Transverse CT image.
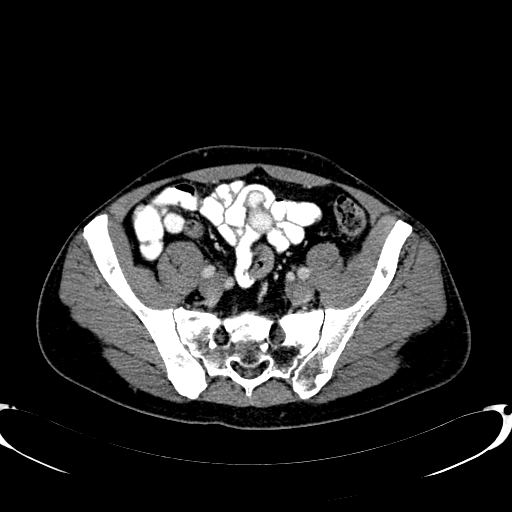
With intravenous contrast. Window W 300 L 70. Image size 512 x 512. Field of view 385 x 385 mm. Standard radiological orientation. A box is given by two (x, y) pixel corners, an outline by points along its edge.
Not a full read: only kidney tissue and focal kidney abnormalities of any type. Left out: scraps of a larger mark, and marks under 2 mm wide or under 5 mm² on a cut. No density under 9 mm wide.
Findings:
The slice lies below the level of the kidneys, by about 8 cm; no kidney tissue is cut.